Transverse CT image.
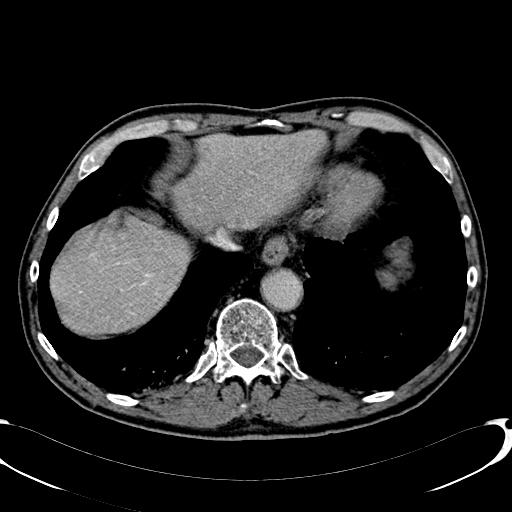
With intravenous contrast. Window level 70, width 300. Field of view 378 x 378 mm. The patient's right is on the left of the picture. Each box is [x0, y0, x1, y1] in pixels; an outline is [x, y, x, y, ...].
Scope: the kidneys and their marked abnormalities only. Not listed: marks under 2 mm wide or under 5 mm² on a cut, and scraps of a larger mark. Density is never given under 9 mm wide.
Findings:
This slice is about 5 cm above the level of the kidneys and shows no kidney.